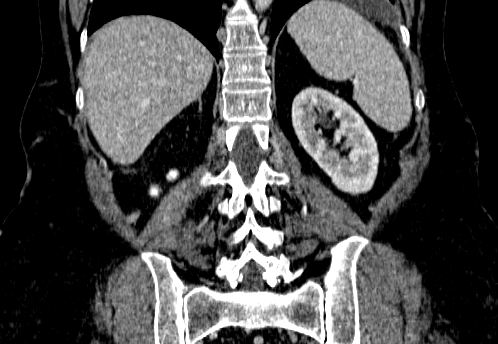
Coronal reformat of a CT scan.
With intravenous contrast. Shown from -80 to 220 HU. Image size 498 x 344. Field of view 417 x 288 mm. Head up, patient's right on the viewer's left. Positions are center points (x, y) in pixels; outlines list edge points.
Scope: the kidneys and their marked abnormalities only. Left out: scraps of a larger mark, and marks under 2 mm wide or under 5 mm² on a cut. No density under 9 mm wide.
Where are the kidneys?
No right kidney on this image. Left kidney tissue: outline (307, 86) (319, 86) (324, 90) (327, 90) (331, 93) (335, 93) (348, 104) (350, 104) (361, 116) (363, 121) (374, 136) (377, 149) (379, 151) (379, 168) (377, 170) (374, 184) (367, 192) (348, 193) (334, 186) (330, 177) (320, 168) (318, 164) (305, 150) (305, 148) (301, 145) (299, 139) (296, 136) (293, 125) (292, 107) (293, 100) (296, 95).
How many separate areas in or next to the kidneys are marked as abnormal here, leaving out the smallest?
One.
Area marked in the left renal sinus, at point (331, 129); marked on only a few slices; lesion or part of the collecting system, not told apart.